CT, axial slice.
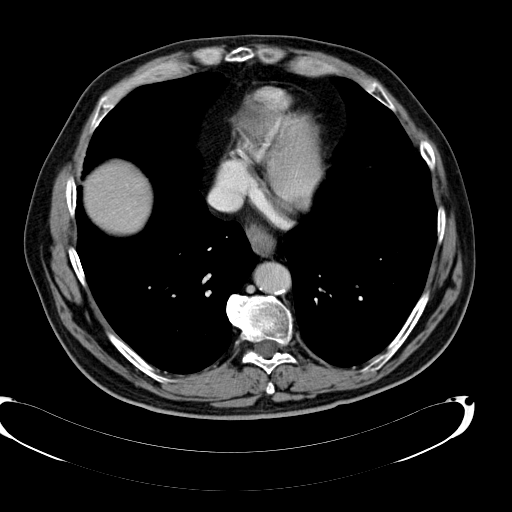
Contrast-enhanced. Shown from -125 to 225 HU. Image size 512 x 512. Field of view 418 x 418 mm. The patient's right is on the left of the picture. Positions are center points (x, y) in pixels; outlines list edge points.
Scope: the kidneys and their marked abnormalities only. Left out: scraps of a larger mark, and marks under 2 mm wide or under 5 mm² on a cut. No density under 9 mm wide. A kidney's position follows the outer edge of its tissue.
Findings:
No kidney is on this slice, which lies roughly 9 cm above the level of the kidneys.